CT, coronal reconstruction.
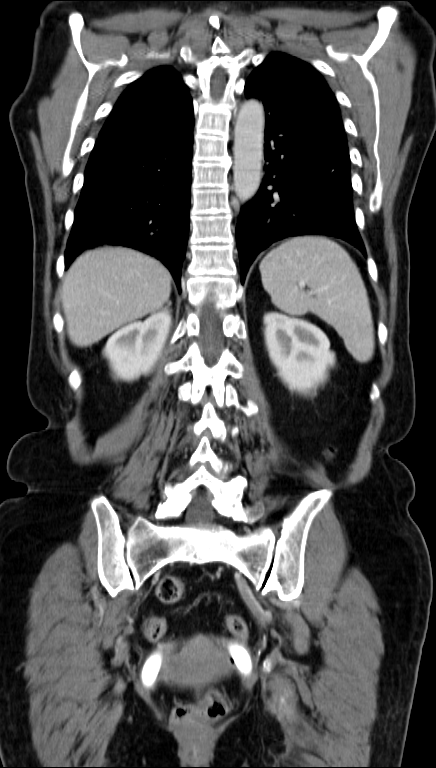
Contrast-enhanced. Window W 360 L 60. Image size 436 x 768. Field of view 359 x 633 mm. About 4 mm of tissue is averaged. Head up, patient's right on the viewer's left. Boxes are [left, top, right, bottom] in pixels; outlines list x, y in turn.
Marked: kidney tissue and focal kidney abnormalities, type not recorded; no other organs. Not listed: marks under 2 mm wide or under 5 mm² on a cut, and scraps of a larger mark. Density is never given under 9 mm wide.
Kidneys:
Right kidney [102, 308, 174, 383]. Left kidney [262, 309, 338, 397].
No focal abnormality is marked in either kidney on this image.